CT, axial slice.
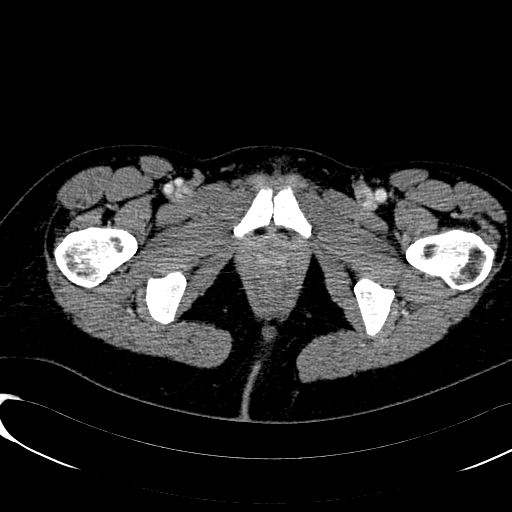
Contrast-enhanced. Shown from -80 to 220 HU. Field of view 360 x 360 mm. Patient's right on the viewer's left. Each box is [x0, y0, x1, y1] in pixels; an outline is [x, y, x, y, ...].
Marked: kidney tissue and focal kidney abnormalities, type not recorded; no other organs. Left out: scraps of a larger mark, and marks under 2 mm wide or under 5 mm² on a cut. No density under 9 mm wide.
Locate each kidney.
No kidney is on this slice, which lies about 19 cm below the level of the kidneys.
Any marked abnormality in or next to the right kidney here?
No.
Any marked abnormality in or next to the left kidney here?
No.